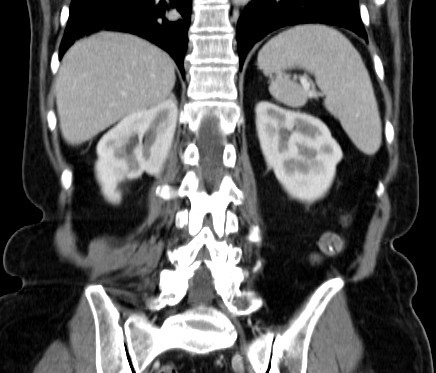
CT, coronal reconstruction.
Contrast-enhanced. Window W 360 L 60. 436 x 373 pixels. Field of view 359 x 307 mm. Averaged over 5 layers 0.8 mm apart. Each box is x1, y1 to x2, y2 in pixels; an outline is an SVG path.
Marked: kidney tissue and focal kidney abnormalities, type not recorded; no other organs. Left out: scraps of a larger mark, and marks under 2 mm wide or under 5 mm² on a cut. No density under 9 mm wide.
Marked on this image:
Right kidney x1=93 y1=97 x2=180 y2=205. Left kidney tissue: x1=254 y1=99 x2=344 y2=204.
No lesion is recorded in either kidney on this cut.